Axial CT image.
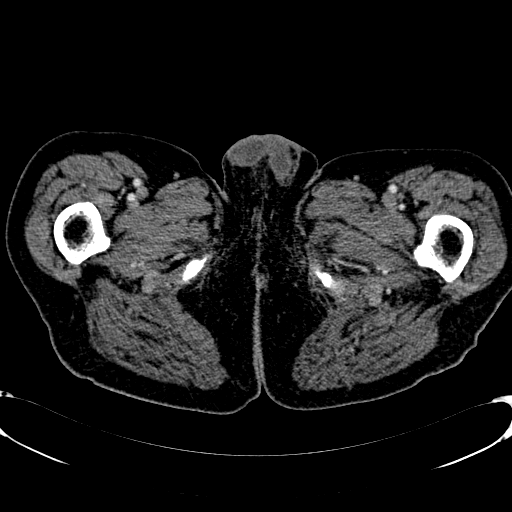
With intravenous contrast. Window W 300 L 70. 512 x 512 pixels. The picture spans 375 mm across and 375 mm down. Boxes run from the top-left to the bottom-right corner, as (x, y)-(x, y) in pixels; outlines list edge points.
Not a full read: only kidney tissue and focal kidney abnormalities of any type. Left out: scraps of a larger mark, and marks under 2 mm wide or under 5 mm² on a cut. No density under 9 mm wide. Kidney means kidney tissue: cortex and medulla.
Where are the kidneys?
No kidney is on this slice, which lies roughly 25 cm below the level of the kidneys.
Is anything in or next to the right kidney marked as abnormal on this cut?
No.
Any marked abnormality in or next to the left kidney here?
No.